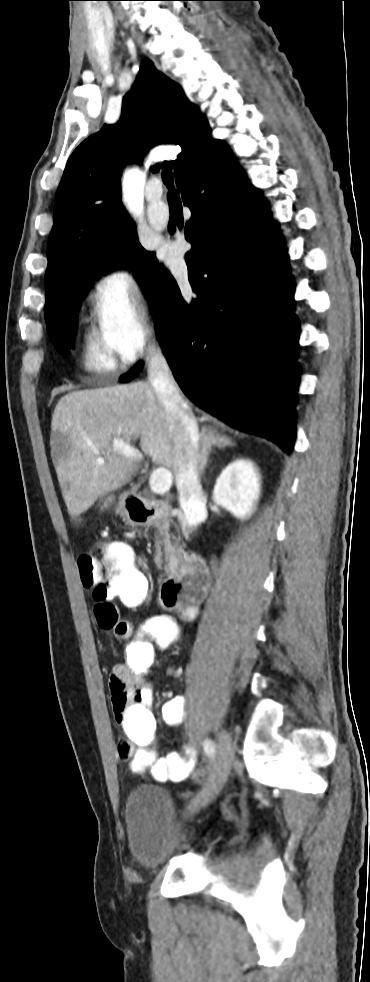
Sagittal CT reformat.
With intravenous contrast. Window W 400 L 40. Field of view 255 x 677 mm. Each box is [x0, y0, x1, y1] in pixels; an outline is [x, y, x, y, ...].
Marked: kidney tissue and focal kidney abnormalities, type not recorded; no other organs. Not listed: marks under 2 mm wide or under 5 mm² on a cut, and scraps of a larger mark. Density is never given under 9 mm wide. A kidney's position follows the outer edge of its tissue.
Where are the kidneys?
The right renal parenchyma is at [212, 457, 262, 520].
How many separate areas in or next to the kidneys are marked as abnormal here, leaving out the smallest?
None.
No focal lesion is recorded in the right kidney on this cut.